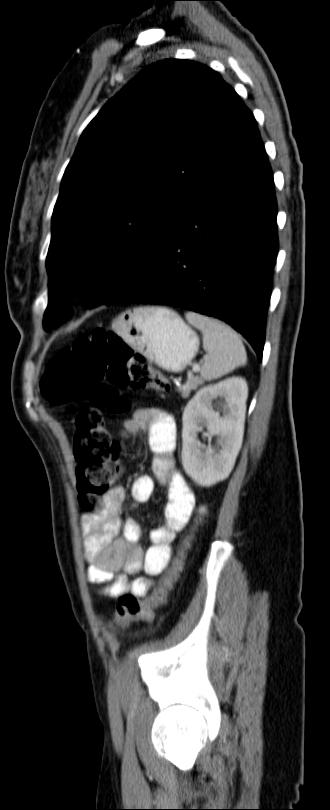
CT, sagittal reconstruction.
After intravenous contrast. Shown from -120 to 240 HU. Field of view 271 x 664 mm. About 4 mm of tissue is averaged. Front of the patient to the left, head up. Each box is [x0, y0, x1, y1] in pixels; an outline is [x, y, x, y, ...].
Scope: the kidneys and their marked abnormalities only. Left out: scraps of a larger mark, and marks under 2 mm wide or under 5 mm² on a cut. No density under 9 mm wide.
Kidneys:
The left renal parenchyma is at [179, 376, 250, 489].
The left kidney shows no marked lesion here.